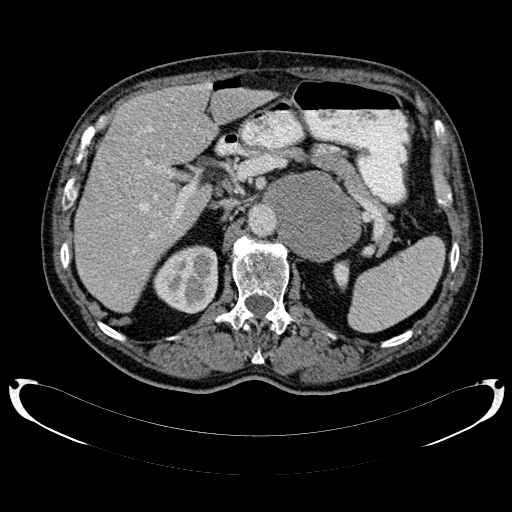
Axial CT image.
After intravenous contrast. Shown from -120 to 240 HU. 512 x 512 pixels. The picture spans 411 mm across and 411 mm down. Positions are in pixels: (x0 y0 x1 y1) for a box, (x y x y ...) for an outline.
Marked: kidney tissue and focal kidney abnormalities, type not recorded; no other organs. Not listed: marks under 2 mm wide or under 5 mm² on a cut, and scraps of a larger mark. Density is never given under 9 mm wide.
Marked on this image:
Right kidney tissue: outline (192 247 206 247 213 250 216 253 218 261 218 280 217 291 209 305 199 312 188 313 180 311 166 304 157 295 155 288 155 279 157 274 171 257 184 249). Left kidney tissue: outline (338 262 347 262 350 265 348 286 345 289 339 287 334 276 334 265), at the level of its upper pole.
No focal abnormality is marked in the left kidney on this image.